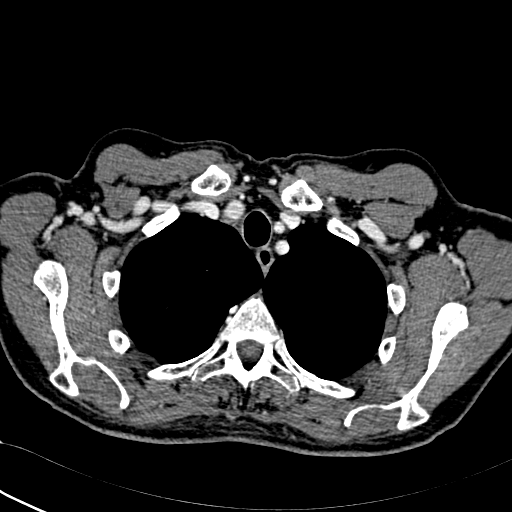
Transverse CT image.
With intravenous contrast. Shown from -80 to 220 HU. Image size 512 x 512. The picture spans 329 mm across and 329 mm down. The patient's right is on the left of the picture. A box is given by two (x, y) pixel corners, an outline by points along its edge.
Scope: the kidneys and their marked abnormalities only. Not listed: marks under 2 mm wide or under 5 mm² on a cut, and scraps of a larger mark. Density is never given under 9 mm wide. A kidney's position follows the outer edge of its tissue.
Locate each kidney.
This slice is roughly 24 cm above the level of the kidney and shows no kidney.
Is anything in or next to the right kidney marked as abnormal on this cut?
No.
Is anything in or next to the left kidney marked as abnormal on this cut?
No.